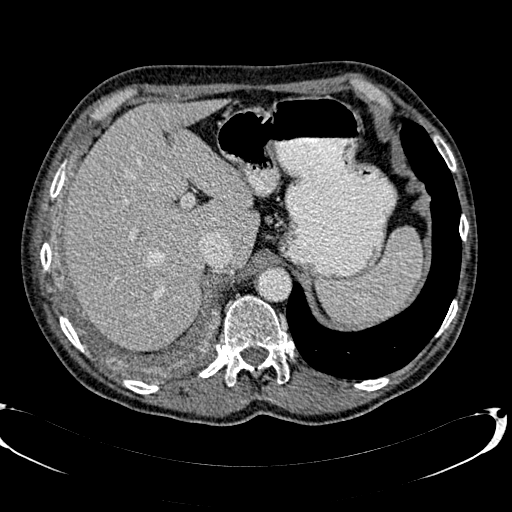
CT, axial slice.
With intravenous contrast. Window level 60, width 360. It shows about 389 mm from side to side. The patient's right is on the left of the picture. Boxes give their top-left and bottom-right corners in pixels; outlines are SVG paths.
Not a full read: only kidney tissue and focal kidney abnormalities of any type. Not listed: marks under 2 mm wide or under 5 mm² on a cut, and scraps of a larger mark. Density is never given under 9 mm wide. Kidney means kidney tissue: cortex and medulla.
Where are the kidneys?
The slice lies above the level of the kidney, by less than 3 cm; no kidney tissue is cut.
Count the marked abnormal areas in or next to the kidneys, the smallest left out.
None.